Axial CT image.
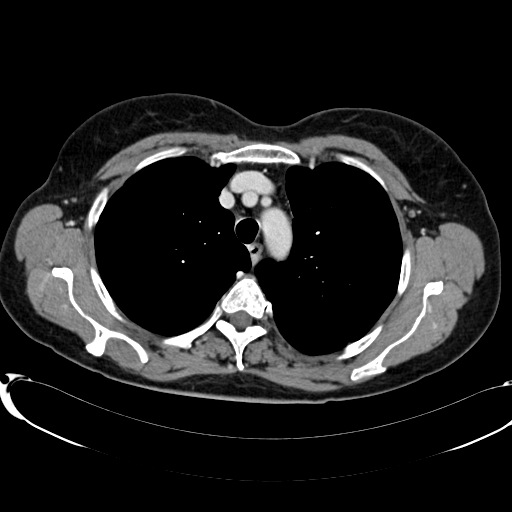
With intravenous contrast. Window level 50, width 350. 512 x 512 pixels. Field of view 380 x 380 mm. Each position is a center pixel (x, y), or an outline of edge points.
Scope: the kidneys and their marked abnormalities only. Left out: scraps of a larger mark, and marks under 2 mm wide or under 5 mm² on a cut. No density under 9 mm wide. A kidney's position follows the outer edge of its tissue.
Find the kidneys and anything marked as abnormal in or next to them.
This slice is roughly 23 cm above the level of the kidneys and shows no kidney.